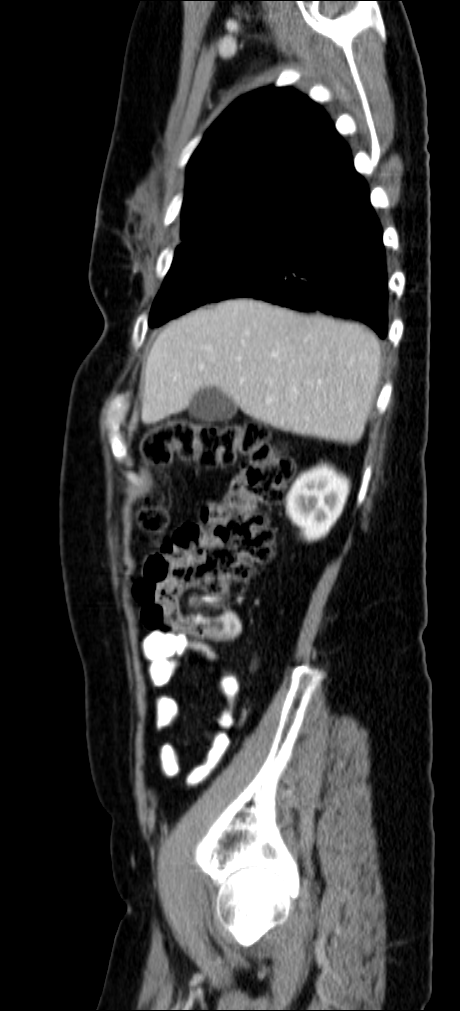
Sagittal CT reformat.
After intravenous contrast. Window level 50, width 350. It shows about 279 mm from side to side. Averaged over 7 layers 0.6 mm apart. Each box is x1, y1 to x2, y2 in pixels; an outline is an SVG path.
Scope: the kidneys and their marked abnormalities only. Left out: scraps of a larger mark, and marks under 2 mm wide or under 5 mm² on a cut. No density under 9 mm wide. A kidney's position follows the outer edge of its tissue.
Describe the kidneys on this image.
Right kidney x1=286 y1=464 x2=351 y2=540.
The right kidney shows no marked lesion here.